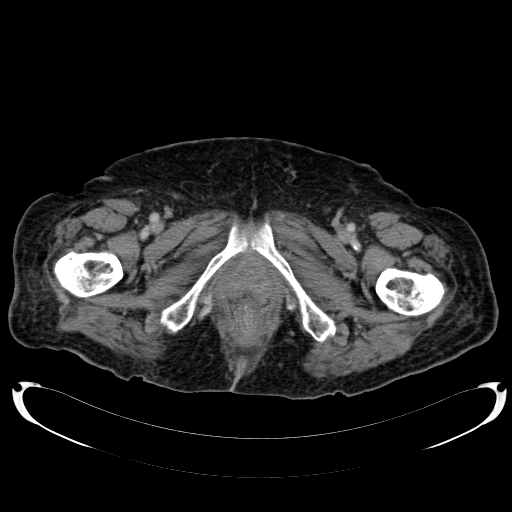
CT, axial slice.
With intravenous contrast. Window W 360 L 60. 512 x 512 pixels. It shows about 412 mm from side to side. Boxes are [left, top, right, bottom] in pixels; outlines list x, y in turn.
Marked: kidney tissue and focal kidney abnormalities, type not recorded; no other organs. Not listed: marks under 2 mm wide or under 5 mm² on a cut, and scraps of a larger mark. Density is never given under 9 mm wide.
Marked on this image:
This slice is about 20 cm below the level of the kidneys and shows no kidney.